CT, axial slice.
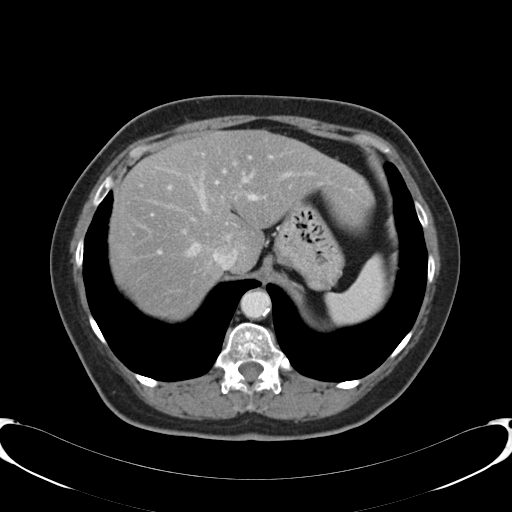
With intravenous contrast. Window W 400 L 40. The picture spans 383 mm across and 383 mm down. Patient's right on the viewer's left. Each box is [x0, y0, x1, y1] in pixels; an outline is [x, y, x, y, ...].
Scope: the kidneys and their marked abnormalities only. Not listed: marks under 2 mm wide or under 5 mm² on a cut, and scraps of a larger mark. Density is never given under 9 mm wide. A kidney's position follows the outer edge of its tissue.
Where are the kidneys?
This slice is roughly 3 cm above the level of the kidneys and shows no kidney.
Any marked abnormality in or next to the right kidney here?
No.
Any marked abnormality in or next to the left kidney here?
No.